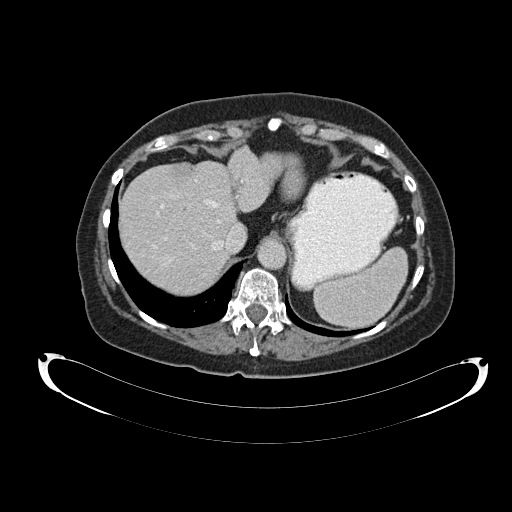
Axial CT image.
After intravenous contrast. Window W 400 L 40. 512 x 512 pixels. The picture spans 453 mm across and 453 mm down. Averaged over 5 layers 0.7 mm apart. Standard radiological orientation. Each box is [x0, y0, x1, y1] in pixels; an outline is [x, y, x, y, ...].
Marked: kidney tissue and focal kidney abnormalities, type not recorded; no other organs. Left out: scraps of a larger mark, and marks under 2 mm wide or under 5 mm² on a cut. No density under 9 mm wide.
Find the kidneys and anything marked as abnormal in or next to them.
This slice is about 3 cm above the level of the kidneys and shows no kidney.